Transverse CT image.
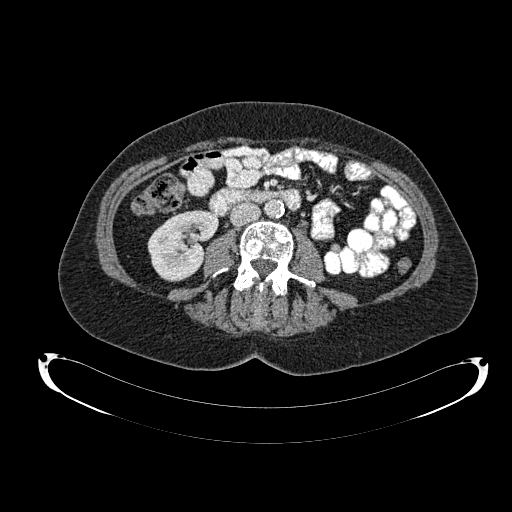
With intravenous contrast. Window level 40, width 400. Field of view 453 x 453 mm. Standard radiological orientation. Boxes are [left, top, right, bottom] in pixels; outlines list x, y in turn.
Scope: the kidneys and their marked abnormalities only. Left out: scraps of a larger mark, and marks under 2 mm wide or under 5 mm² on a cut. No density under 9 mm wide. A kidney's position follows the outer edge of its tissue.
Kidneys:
Right kidney tissue: outline [190, 211, 207, 211, 210, 214, 217, 216, 219, 221, 218, 228, 214, 235, 207, 241, 197, 241, 199, 236, 196, 234, 199, 234, 200, 232, 195, 227, 193, 227, 188, 231, 184, 232, 182, 234, 183, 236, 180, 241, 179, 250, 177, 251, 180, 254, 186, 248, 189, 249, 196, 242, 202, 247, 203, 251, 201, 266, 191, 276, 181, 280, 172, 281, 165, 279, 158, 274, 154, 267, 153, 261, 151, 260, 148, 248, 150, 237, 167, 220, 177, 215, 184, 214, 185, 212]. No left kidney on this image.
No focal abnormality is recorded in the right kidney on this cut.